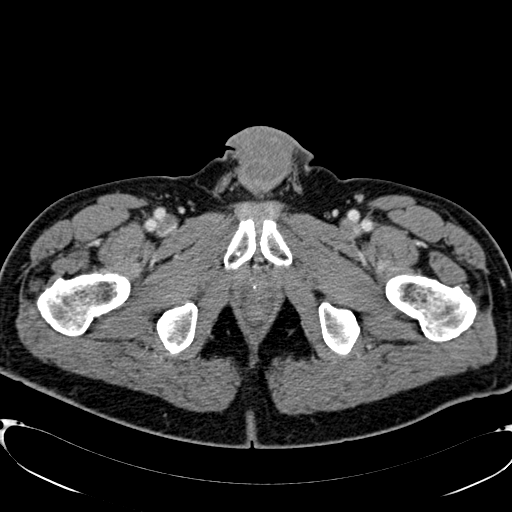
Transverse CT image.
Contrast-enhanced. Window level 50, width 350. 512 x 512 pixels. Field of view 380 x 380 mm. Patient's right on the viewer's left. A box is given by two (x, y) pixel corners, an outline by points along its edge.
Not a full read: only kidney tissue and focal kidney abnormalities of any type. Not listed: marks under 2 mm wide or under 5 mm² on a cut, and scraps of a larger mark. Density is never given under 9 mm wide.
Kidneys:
This slice is roughly 21 cm below the level of the kidney and shows no kidney.